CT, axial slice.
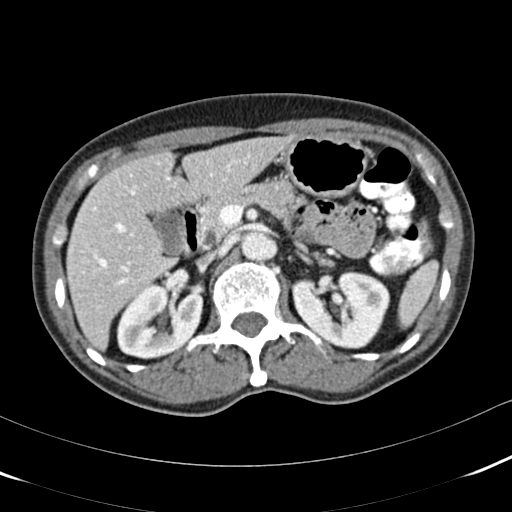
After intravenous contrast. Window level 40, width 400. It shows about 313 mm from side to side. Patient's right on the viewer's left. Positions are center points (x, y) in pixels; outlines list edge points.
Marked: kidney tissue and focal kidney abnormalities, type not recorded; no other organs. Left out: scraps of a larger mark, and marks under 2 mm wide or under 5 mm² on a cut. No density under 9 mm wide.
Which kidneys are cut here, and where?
Right kidney tissue: outline (153, 285) (159, 286) (166, 291) (165, 309) (158, 316) (155, 317) (150, 322) (149, 324) (151, 327) (155, 329) (155, 331) (158, 334) (172, 331) (173, 315) (176, 311) (177, 304) (191, 293) (196, 293) (201, 298) (203, 298) (203, 310) (200, 322) (186, 343) (168, 355) (151, 359) (143, 359) (140, 357) (136, 357) (134, 355) (127, 355) (120, 348) (117, 339) (119, 324) (122, 320) (125, 310) (137, 295). Left kidney tissue: outline (344, 273) (363, 273) (364, 275) (373, 276) (386, 286) (386, 289) (389, 293) (388, 309) (384, 313) (383, 322) (381, 323) (380, 330) (376, 333) (375, 337) (365, 347) (361, 349) (342, 348) (339, 345) (332, 344) (323, 335) (319, 334) (316, 330) (312, 329) (308, 324) (306, 324) (303, 318) (299, 316) (298, 310) (294, 306) (294, 283) (304, 280) (311, 281) (310, 285) (313, 291) (317, 294) (317, 297) (321, 299) (322, 303) (324, 304) (324, 308) (326, 309) (330, 318) (336, 324) (343, 326) (345, 322) (352, 316) (352, 313) (350, 312) (350, 309) (347, 306) (347, 299) (345, 298) (344, 292) (342, 291) (339, 285) (340, 276), cut through its middle third.
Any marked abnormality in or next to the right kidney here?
No. The right kidney shows no marked focal lesion here.
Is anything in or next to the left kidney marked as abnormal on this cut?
No. The left kidney shows no marked focal lesion here.